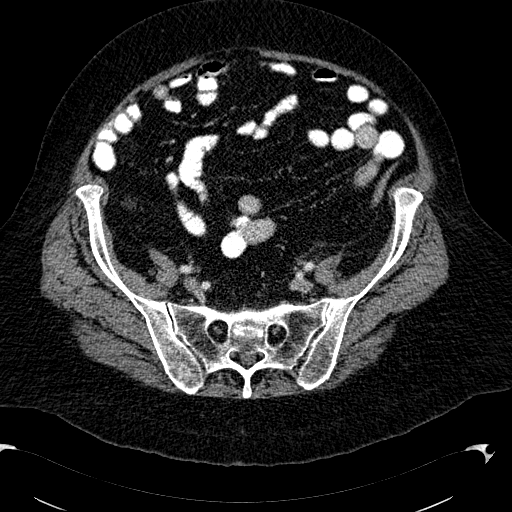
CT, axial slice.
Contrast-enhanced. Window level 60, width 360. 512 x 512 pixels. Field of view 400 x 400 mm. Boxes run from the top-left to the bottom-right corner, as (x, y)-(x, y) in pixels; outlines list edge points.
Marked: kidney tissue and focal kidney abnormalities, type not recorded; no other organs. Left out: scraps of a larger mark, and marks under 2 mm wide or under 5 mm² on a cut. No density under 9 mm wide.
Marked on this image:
No kidney is on this slice, which lies about 8 cm below the level of the kidneys.